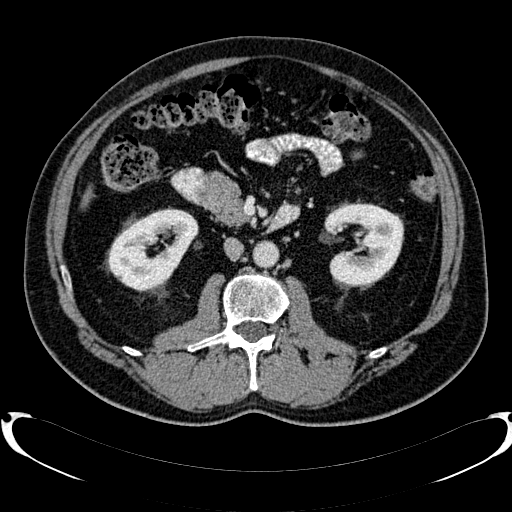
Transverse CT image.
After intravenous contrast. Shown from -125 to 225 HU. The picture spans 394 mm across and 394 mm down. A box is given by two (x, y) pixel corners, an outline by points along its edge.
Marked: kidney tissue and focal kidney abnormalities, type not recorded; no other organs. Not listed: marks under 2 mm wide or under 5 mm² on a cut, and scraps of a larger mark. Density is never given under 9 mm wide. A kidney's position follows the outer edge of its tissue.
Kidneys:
Right kidney (108, 207)-(200, 292). Left kidney tissue: (324, 202)-(406, 287); the slice crosses its mid portion.
Lesion of the right kidney, at (116, 274)-(124, 282); smaller than 5 mm in this plane.
No focal abnormality is marked in the left kidney on this image.